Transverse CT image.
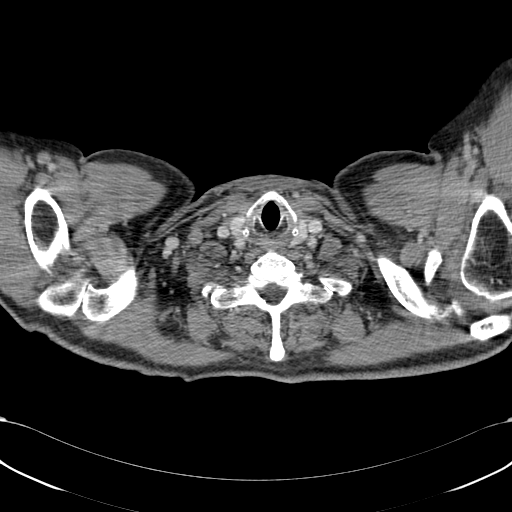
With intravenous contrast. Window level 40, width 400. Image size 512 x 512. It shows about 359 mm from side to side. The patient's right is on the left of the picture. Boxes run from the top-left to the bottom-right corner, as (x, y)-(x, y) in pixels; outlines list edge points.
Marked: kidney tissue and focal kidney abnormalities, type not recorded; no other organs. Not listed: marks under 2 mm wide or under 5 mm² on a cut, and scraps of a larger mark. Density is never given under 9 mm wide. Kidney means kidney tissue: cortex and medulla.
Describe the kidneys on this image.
No kidney is on this slice, which lies about 30 cm above the level of the kidneys.